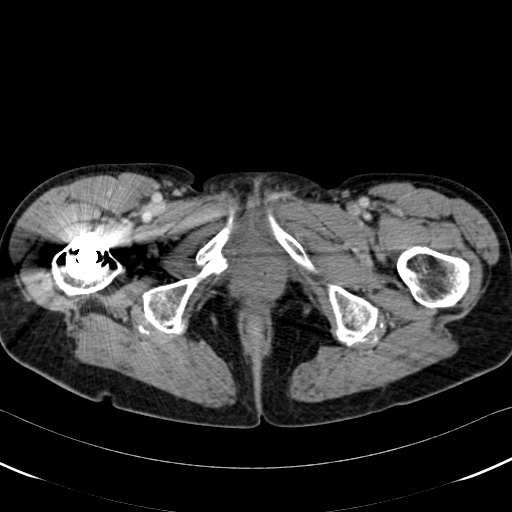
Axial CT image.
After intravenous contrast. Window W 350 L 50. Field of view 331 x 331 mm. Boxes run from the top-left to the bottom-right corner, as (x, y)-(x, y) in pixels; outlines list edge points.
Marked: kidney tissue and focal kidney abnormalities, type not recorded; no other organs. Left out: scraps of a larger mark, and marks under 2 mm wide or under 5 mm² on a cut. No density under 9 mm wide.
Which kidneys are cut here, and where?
This slice is roughly 15 cm below the level of the kidneys and shows no kidney.
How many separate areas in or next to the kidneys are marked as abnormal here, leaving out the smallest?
None.